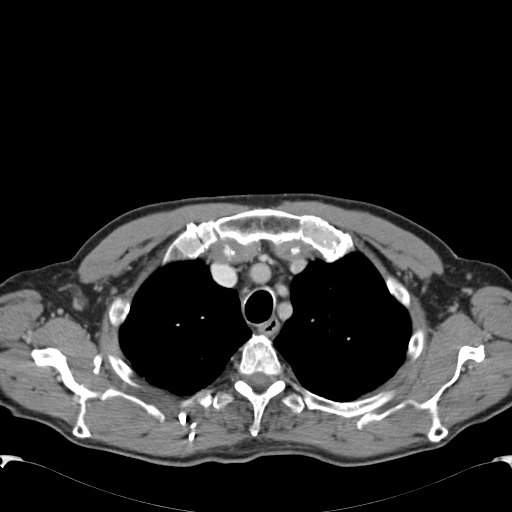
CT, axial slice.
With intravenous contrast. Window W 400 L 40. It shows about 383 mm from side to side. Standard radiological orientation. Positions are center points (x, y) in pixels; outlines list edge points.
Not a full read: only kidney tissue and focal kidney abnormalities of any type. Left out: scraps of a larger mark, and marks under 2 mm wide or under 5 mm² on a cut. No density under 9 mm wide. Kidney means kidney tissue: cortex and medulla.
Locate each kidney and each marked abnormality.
No kidney is on this slice, which lies about 21 cm above the level of the kidneys.